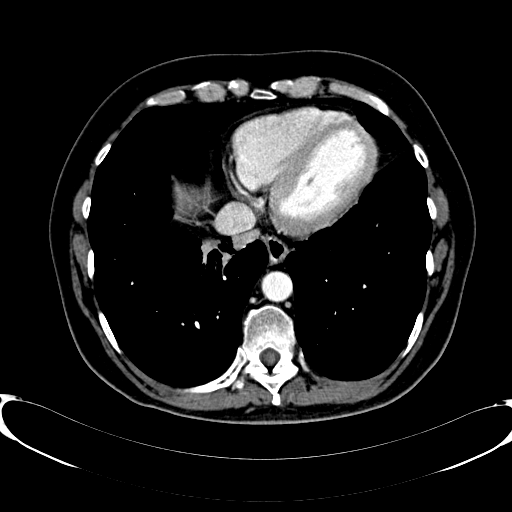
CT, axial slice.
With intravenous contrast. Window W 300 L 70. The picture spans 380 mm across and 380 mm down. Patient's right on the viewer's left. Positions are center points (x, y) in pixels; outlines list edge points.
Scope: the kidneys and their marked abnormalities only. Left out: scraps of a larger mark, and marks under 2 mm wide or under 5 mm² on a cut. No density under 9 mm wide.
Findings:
No kidney is on this slice, which lies about 9 cm above the level of the kidneys.